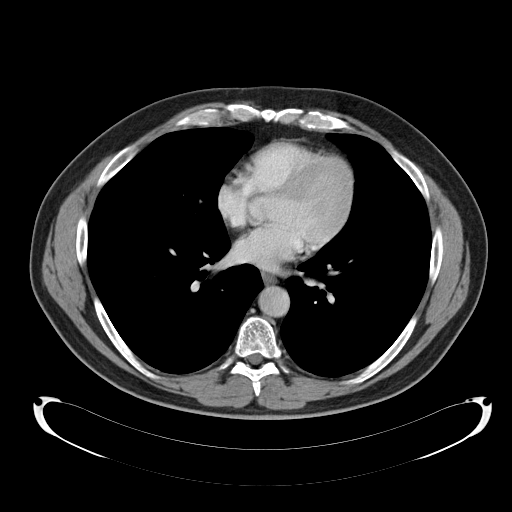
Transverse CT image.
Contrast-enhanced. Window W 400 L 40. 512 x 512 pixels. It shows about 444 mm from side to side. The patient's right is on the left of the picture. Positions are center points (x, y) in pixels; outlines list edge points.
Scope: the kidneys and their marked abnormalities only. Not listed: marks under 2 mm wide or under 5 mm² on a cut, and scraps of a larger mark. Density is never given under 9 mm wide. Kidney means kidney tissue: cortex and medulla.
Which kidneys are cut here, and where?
This slice is about 13 cm above the level of the kidneys and shows no kidney.
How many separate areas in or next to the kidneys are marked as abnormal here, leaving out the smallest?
None.